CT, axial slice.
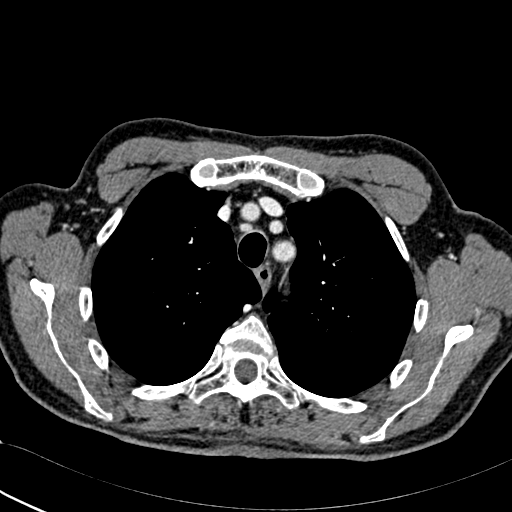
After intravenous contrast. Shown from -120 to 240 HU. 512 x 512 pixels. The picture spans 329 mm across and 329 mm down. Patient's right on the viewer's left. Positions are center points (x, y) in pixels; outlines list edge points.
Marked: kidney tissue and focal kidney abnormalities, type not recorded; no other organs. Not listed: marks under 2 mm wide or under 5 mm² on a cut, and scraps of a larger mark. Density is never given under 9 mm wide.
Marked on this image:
This slice is about 21 cm above the level of the kidney and shows no kidney.